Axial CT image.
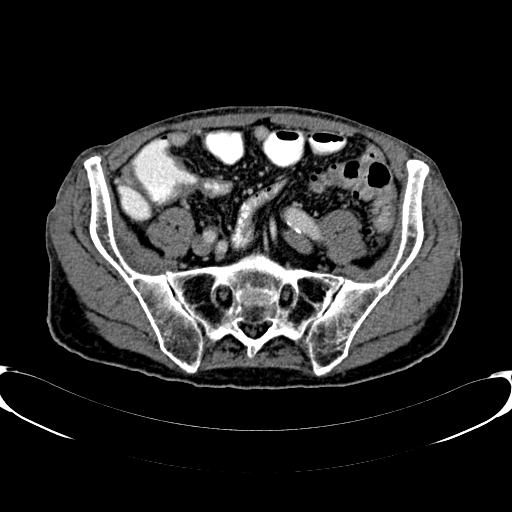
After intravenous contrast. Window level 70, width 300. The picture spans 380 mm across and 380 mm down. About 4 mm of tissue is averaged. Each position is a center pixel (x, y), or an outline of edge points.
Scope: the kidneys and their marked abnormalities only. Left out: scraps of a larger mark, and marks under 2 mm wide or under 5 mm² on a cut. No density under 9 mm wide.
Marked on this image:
This slice is about 11 cm below the level of the kidneys and shows no kidney.